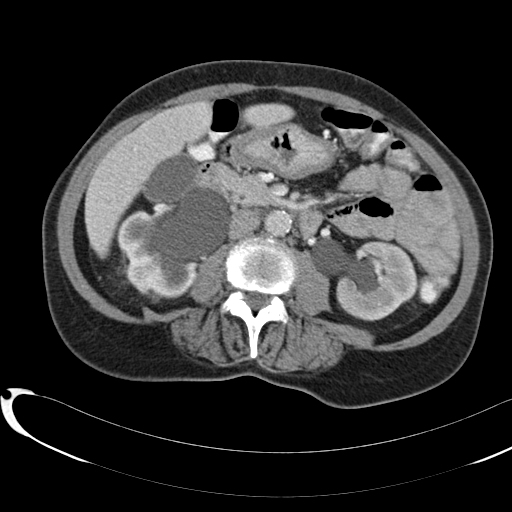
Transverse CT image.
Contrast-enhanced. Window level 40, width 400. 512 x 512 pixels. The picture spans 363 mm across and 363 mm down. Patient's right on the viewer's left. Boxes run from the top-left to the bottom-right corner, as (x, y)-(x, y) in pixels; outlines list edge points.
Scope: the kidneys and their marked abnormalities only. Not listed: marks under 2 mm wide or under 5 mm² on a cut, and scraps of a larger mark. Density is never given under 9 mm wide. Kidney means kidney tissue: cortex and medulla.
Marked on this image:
Right kidney (117, 210)-(198, 300). Left kidney (335, 239)-(419, 322).
No focal abnormality is marked in either kidney on this image.